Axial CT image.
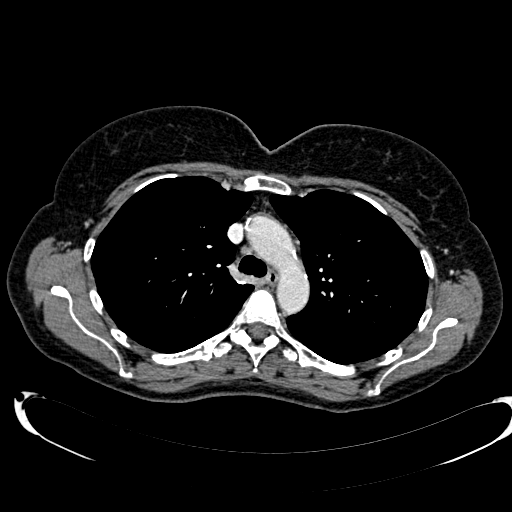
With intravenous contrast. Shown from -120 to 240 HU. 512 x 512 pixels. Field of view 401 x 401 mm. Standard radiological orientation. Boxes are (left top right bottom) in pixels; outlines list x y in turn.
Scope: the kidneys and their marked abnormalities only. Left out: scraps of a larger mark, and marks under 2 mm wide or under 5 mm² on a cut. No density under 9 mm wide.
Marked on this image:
This slice is roughly 20 cm above the level of the kidneys and shows no kidney.